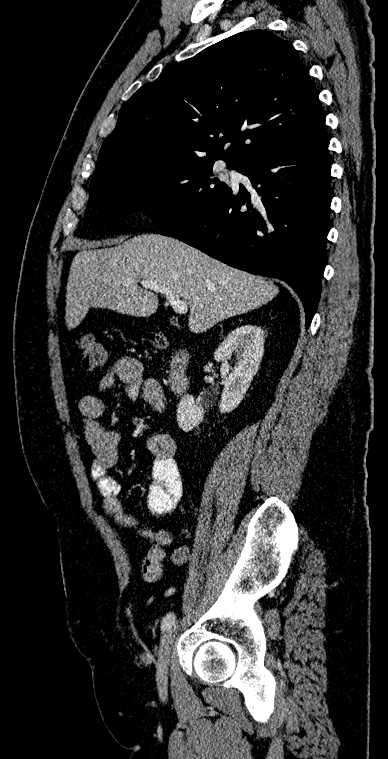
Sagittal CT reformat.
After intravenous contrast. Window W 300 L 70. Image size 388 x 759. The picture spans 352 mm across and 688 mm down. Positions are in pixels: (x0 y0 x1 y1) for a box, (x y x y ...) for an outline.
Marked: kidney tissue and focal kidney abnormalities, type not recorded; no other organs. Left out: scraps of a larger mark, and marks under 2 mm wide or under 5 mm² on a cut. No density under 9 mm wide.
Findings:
Right kidney tissue: in two parts, outline (186 395 192 396 198 403 198 405 203 412 203 418 204 419 204 423 200 423 191 432 186 432 183 430 180 427 180 425 177 423 176 419 178 404 182 397) and outline (250 324 259 327 264 334 264 348 260 366 247 392 238 405 229 412 219 412 220 402 222 399 224 389 224 383 220 376 222 364 213 357 216 349 232 331 236 328).
No focal lesion is recorded in the right kidney on this cut.